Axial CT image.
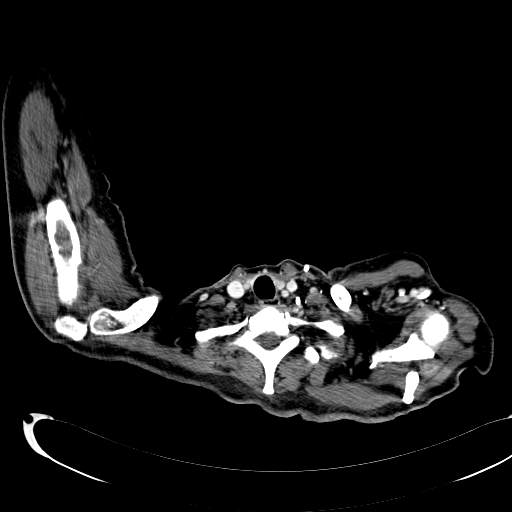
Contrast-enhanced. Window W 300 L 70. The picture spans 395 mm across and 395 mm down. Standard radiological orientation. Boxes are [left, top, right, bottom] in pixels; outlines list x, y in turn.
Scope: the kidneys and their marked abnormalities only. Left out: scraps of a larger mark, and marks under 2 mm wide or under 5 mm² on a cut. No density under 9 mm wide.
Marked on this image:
The slice lies above the level of the kidneys, by roughly 22 cm; no kidney tissue is cut.